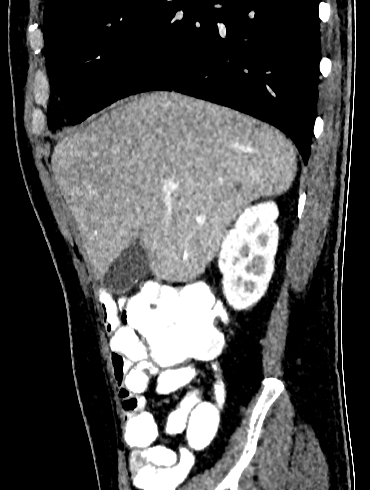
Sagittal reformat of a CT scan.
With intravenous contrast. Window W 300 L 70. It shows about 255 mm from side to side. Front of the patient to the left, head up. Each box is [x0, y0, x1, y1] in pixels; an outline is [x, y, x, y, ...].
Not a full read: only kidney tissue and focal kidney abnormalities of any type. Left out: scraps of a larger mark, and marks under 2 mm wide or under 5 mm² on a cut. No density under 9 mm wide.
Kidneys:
The right renal parenchyma is at [217, 200, 281, 313].